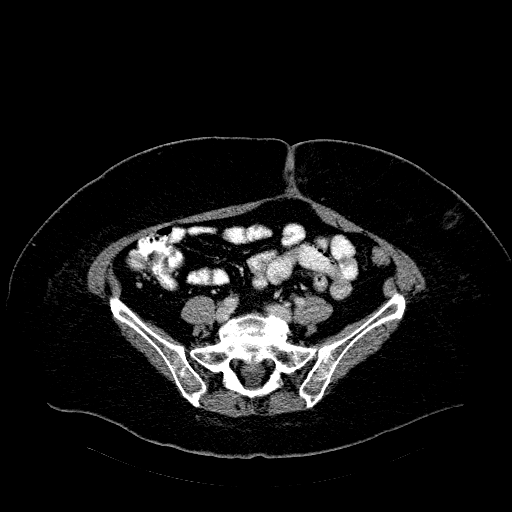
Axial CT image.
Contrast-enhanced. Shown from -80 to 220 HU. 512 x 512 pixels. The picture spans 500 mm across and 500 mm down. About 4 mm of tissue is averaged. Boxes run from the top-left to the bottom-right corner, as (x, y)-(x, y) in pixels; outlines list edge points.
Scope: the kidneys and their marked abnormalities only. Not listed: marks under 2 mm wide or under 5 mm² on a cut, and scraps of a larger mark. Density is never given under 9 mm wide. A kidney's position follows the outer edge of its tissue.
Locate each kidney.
This slice is about 8 cm below the level of the kidneys and shows no kidney.
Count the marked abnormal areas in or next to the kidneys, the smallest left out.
None.